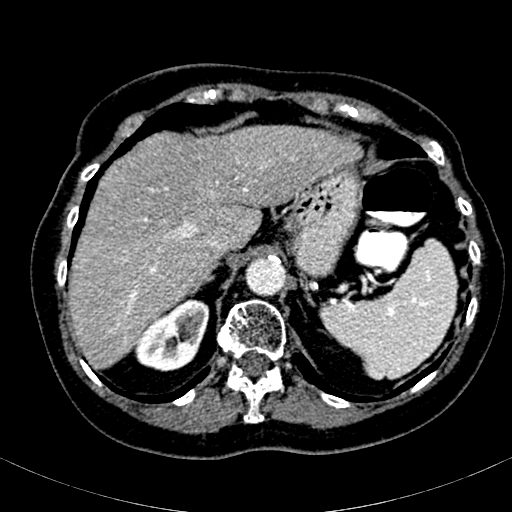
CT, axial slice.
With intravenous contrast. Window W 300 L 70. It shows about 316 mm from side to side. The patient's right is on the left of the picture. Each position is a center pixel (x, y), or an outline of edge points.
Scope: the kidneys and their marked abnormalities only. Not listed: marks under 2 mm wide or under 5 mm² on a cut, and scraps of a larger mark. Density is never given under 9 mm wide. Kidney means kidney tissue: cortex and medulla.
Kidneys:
Right kidney tissue: outline (188, 301) (198, 301) (199, 303) (203, 303) (204, 305) (206, 305) (206, 307) (208, 308) (208, 325) (204, 330) (203, 339) (199, 343) (198, 350) (196, 351) (196, 355) (193, 357) (193, 360) (189, 361) (185, 366) (182, 366) (181, 368) (171, 369) (170, 371) (160, 371) (159, 369) (143, 365) (138, 358) (138, 345) (139, 340) (143, 338) (144, 332) (154, 322) (164, 318) (165, 316) (168, 316) (173, 309) (176, 309) (178, 306) (184, 305); the slice crosses its upper pole. This cut lies at the very end of the left kidney.
No focal abnormality is marked in the right kidney on this image.